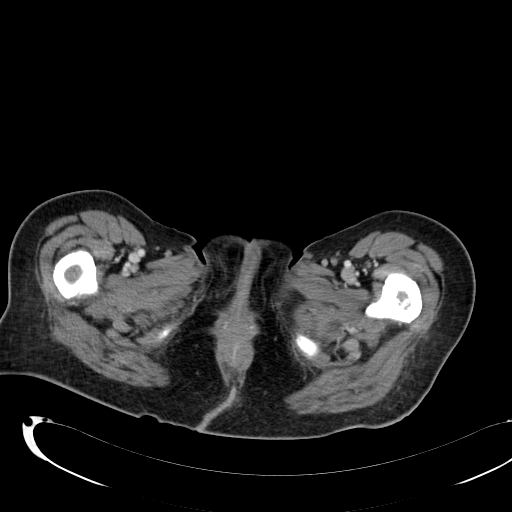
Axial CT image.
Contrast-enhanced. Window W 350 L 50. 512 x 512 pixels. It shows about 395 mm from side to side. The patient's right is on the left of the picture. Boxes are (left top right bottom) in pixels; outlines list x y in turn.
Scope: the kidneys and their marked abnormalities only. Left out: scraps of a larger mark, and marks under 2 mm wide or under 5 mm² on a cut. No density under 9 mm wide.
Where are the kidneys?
This slice is about 20 cm below the level of the kidneys and shows no kidney.
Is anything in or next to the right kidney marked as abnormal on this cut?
No.
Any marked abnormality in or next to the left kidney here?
No.